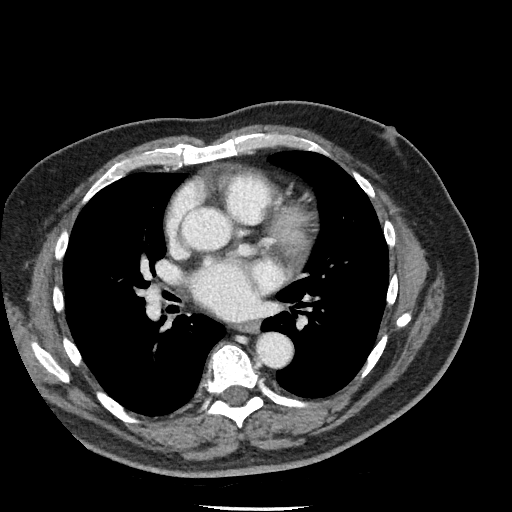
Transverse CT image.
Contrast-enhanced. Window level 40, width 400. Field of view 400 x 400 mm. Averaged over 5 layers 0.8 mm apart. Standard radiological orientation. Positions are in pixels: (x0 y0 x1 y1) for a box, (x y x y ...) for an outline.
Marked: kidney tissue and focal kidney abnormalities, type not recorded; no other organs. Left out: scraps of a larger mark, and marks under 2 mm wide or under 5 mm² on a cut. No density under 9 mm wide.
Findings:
No kidney is on this slice, which lies about 10 cm above the level of the kidney.